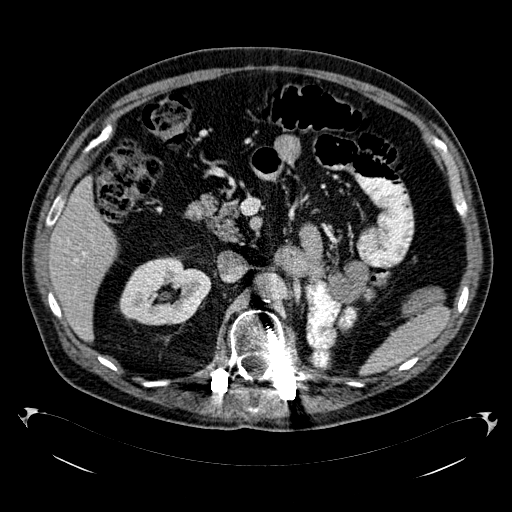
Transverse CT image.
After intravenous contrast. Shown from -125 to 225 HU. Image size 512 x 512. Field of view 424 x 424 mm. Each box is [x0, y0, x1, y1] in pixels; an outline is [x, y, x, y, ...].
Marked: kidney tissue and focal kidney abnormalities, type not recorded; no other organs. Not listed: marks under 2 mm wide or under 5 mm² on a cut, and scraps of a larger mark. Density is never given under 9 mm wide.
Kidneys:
Right kidney tissue: outline [162, 258, 177, 258, 180, 261, 184, 270, 195, 269, 202, 272, 209, 278, 210, 292, 208, 292, 194, 314, 189, 319, 181, 323, 151, 325, 134, 318, 129, 318, 125, 314, 123, 315, 121, 298, 133, 274, 143, 265]. The left renal fossa holds no kidney.
No abnormality is recorded in the right kidney on this cut.